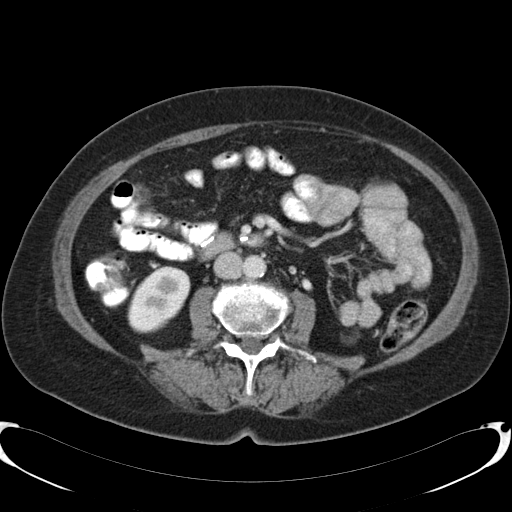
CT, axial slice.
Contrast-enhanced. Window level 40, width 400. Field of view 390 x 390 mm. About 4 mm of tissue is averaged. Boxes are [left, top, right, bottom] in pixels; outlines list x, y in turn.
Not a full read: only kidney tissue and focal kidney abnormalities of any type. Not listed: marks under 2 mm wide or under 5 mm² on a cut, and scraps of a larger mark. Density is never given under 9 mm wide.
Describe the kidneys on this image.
Right kidney tissue: [127, 265, 192, 334], at the level of its lower third. No left kidney on this image.